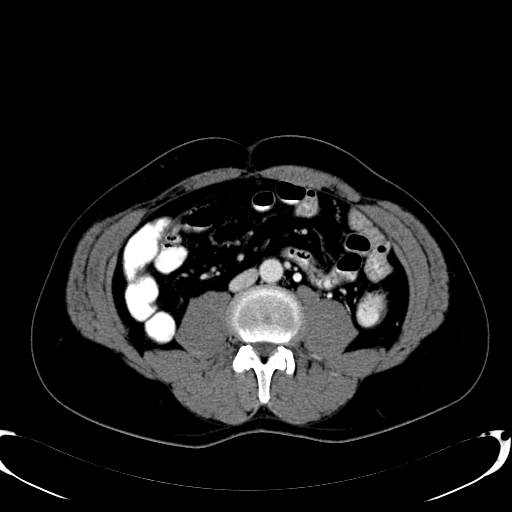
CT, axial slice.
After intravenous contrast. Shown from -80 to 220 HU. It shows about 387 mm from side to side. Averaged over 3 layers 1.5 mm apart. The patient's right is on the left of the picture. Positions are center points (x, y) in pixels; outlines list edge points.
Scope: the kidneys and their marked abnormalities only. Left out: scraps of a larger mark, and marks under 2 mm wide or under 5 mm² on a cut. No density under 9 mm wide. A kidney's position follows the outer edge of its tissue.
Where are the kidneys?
This slice is about 4 cm below the level of the kidney and shows no kidney.
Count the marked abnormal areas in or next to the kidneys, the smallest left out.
None.